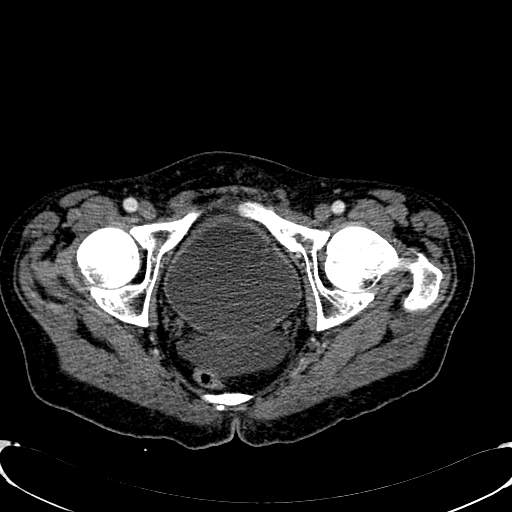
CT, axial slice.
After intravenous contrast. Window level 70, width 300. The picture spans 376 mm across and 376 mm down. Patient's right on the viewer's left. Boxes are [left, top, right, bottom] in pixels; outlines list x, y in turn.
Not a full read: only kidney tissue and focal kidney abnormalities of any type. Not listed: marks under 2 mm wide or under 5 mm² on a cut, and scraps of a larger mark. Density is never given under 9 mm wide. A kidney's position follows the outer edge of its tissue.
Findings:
The slice lies below the level of the kidneys, by roughly 16 cm; no kidney tissue is cut.